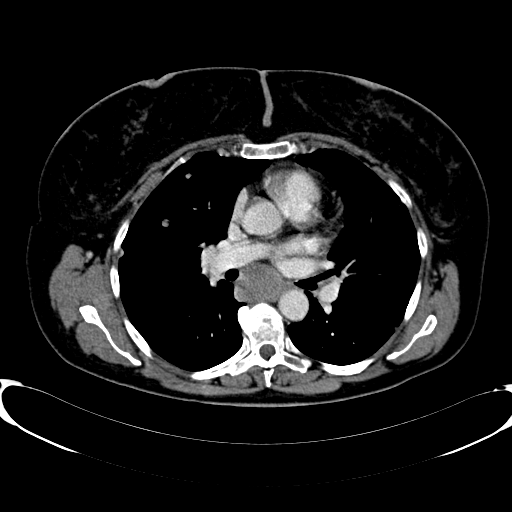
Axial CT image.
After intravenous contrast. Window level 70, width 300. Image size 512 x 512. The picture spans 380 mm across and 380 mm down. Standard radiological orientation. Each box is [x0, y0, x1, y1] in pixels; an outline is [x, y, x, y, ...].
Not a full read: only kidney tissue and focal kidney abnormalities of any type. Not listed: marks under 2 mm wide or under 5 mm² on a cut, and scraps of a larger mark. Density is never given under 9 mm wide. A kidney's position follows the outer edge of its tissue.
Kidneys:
This slice is about 10 cm above the level of the kidneys and shows no kidney.